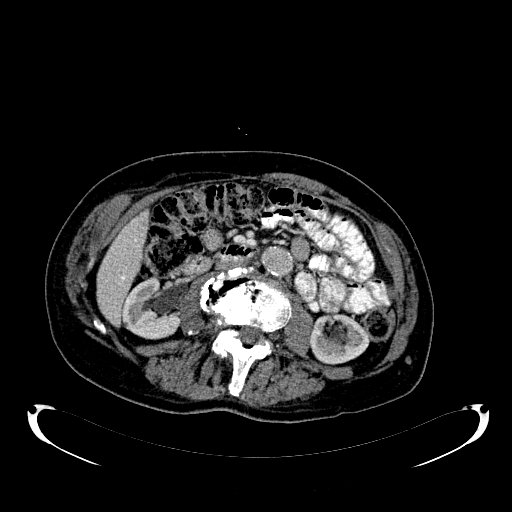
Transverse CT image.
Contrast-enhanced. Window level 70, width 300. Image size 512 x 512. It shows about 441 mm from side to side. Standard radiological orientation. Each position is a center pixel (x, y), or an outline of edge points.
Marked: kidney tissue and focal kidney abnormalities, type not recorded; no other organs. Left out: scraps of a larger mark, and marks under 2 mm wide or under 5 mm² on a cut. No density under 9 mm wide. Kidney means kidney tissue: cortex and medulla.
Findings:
Right kidney tissue: outline (152, 277) (156, 277) (158, 280) (159, 289) (157, 293) (145, 304) (145, 309) (156, 312) (160, 317) (165, 315) (176, 315) (180, 318) (180, 325) (172, 336) (158, 340) (149, 340) (139, 337) (128, 330) (129, 324) (127, 322) (124, 322) (122, 316) (124, 302) (131, 291) (139, 283) (151, 279); the slice crosses its interpolar region. Left kidney tissue: outline (329, 313) (336, 313) (333, 314) (333, 315) (346, 315) (353, 318) (356, 322) (365, 327) (368, 335) (370, 334) (370, 342) (366, 351) (358, 358) (344, 363) (339, 363) (338, 365) (329, 365) (328, 363) (319, 361) (313, 354) (310, 342) (314, 331) (315, 323) (318, 318) (328, 315).
| Finding | Site and notes | Size | Density | Location |
|---|---|---|---|---|
| lesion, right kidney | posterolateral part | 6 x 6 mm | - | center (125, 325) |
The left kidney shows no marked lesion here.